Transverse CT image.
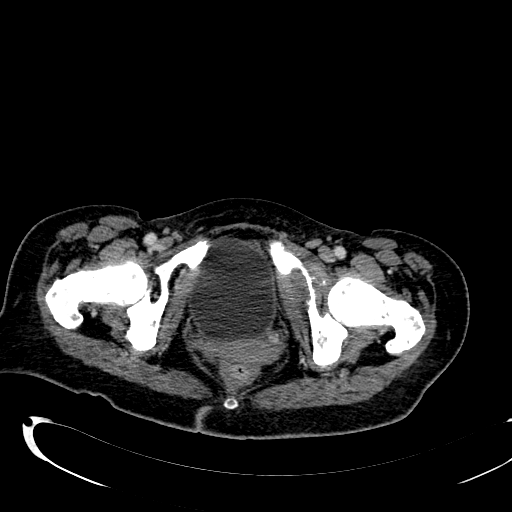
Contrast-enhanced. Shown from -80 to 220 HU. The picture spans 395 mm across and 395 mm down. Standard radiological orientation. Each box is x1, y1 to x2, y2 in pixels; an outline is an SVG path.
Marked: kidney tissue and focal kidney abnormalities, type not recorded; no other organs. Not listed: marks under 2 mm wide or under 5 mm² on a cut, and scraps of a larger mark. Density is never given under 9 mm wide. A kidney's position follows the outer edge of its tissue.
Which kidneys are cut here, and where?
No kidney is on this slice, which lies about 15 cm below the level of the kidneys.
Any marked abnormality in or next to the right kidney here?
No.
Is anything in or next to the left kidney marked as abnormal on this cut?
No.